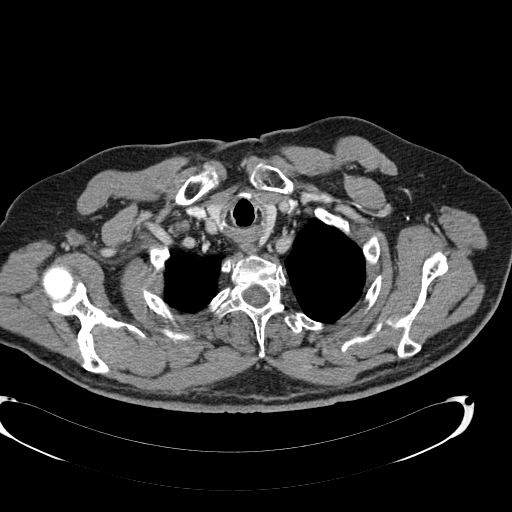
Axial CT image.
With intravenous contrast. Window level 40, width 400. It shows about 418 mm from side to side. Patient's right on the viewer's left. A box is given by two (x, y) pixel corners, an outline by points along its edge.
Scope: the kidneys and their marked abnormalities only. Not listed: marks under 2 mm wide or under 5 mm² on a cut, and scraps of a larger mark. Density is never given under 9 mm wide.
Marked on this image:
This slice is roughly 25 cm above the level of the kidneys and shows no kidney.